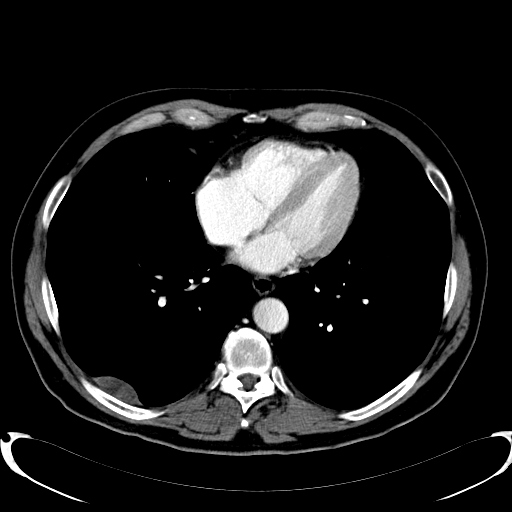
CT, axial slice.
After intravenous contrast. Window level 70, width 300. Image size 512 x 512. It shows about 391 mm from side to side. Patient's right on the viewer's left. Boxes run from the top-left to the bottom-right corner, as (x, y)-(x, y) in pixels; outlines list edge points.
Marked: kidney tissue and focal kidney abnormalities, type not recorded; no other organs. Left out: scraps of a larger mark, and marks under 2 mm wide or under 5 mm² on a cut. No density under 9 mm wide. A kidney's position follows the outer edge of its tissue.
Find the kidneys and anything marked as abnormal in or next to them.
This slice is about 11 cm above the level of the kidney and shows no kidney.